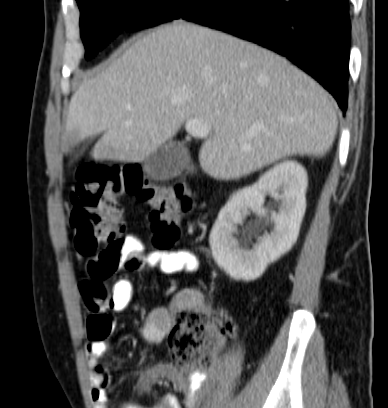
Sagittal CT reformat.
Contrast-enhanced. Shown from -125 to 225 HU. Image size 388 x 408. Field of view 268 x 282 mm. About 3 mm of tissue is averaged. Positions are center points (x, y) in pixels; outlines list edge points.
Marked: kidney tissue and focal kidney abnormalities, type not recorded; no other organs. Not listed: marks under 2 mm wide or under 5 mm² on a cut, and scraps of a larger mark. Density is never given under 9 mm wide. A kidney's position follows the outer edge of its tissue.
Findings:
Right kidney tissue: outline (284, 161) (294, 161) (298, 163) (304, 168) (307, 173) (308, 186) (305, 194) (306, 208) (304, 217) (300, 223) (298, 236) (291, 249) (270, 263) (258, 278) (251, 282) (238, 282) (223, 270) (222, 267) (218, 264) (213, 254) (210, 246) (210, 234) (212, 227) (216, 221) (219, 212) (236, 192) (249, 185) (256, 184) (261, 176) (269, 169).
The right kidney shows no marked focal lesion here.